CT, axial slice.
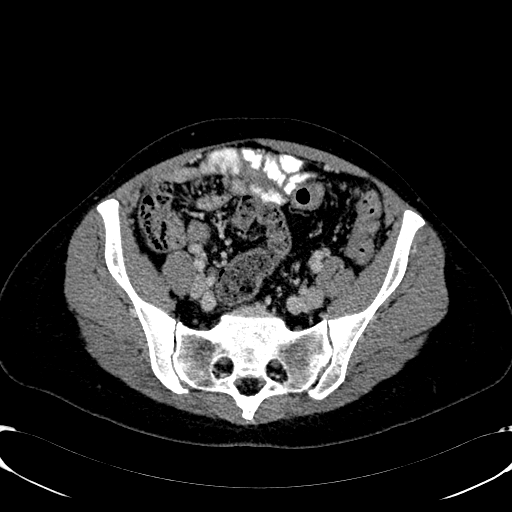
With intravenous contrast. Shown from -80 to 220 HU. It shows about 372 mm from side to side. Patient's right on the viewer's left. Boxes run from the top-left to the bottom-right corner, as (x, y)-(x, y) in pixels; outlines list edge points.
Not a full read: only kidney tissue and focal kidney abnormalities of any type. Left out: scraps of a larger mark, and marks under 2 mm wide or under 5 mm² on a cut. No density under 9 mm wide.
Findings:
No kidney is on this slice, which lies roughly 7 cm below the level of the kidneys.